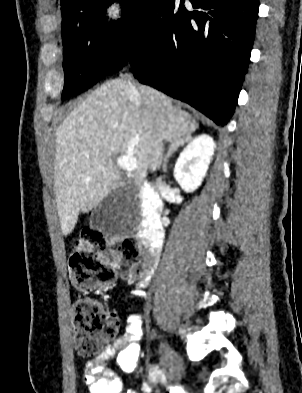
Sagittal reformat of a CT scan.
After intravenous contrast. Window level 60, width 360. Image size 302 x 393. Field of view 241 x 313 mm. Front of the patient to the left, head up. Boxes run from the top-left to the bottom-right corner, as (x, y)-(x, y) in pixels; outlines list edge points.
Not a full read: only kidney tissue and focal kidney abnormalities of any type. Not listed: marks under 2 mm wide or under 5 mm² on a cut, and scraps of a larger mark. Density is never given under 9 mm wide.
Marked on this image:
Right kidney tissue: outline (200, 135) (210, 135) (214, 139) (216, 150) (210, 162) (210, 166) (200, 186) (195, 191) (187, 192) (183, 190) (178, 184) (175, 178) (174, 165) (178, 157) (188, 144).
No abnormality is recorded in the right kidney on this cut.